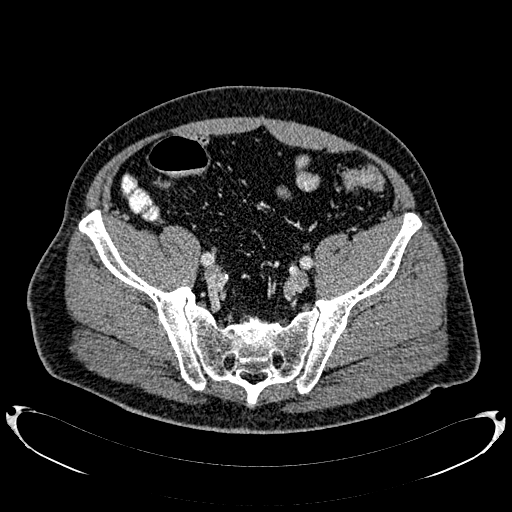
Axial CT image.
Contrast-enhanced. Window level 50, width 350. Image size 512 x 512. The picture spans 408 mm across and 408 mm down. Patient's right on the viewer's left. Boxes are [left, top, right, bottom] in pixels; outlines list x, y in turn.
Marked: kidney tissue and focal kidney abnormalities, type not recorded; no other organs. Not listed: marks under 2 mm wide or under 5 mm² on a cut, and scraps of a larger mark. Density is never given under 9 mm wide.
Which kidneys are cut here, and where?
The slice lies below the level of the kidneys, by roughly 6 cm; no kidney tissue is cut.
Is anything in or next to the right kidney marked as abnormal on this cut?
No.
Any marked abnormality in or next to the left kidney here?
No.